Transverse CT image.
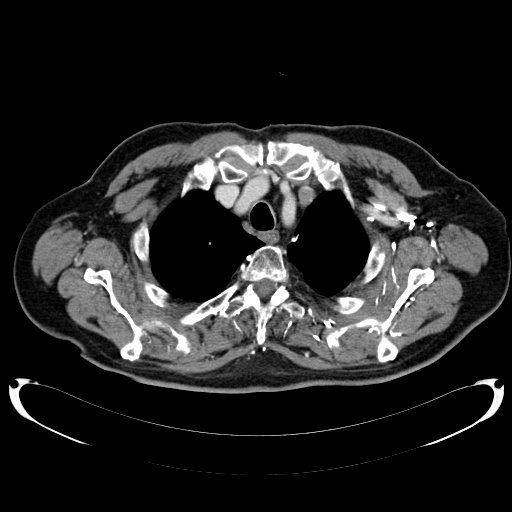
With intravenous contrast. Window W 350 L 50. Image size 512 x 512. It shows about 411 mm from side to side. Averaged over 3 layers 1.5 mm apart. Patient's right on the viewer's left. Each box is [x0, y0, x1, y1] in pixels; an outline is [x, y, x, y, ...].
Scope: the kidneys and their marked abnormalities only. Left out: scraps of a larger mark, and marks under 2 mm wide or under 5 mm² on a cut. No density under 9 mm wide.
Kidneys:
This slice is about 24 cm above the level of the kidneys and shows no kidney.